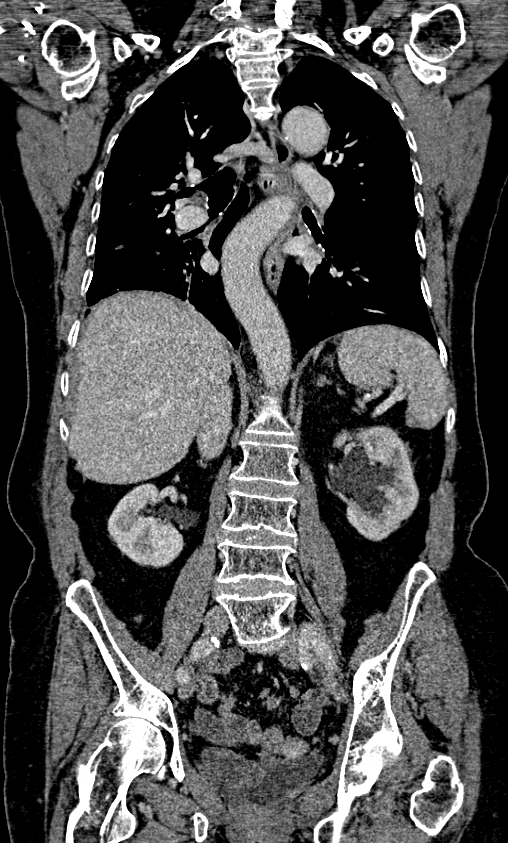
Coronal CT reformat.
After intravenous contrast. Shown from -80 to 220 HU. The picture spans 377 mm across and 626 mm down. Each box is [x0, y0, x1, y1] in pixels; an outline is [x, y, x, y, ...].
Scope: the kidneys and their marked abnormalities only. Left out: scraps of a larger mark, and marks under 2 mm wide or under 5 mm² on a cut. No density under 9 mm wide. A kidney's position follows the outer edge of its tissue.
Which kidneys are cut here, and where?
Right kidney tissue: outline [142, 484, 153, 484, 158, 489, 157, 501, 145, 508, 143, 510, 144, 513, 147, 516, 154, 518, 162, 525, 171, 525, 176, 527, 183, 538, 183, 548, 174, 559, 164, 566, 145, 565, 133, 560, 117, 548, 115, 541, 112, 539, 112, 536, 108, 530, 108, 521, 120, 500]. Left kidney tissue: outline [378, 427, 392, 429, 405, 443, 415, 481, 419, 490, 419, 504, 400, 527, 391, 534, 381, 541, 370, 541, 360, 534, 348, 521, 348, 502, 355, 502, 356, 505, 366, 511, 382, 511, 384, 501, 387, 499, 386, 497, 388, 495, 388, 493, 384, 490, 384, 487, 390, 484, 394, 474, 387, 468, 382, 467, 375, 462, 372, 462, 368, 451, 361, 442, 357, 440, 347, 440, 337, 449, 334, 445, 334, 440, 337, 436, 341, 435, 345, 431, 365, 430].
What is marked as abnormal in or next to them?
No focal abnormality is marked in either kidney on this image.